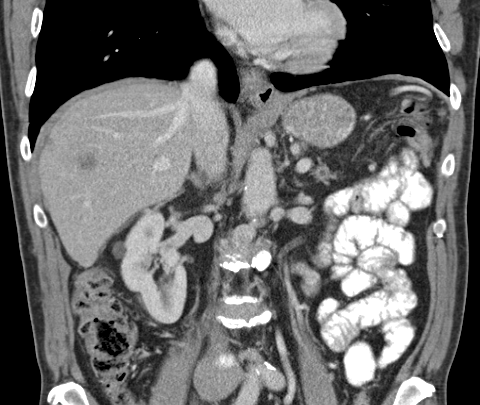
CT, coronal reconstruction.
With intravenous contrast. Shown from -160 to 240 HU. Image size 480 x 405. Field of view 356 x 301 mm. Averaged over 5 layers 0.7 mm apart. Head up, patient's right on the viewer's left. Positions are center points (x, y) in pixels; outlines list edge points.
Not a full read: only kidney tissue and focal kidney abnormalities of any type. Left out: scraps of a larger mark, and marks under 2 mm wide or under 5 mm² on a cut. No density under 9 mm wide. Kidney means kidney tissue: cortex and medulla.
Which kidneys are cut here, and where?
Right kidney tissue: outline (147, 210) (156, 211) (161, 216) (164, 225) (162, 239) (155, 248) (153, 254) (155, 256) (157, 256) (162, 255) (170, 250) (174, 250) (180, 254) (179, 257) (181, 262) (187, 271) (187, 295) (185, 299) (184, 310) (182, 316) (178, 321) (173, 323) (163, 323) (157, 321) (136, 296) (129, 290) (124, 279) (122, 265) (127, 251) (125, 241) (131, 229) (142, 218) (145, 211). The left kidney is not seen on this cut.
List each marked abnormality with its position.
The right kidney has a focal lesion of 12 mm, lateral mid portion, at center (120, 250); attenuation near 10 HU, near water density, lower than the kidney tissue beside it (about 140 HU).